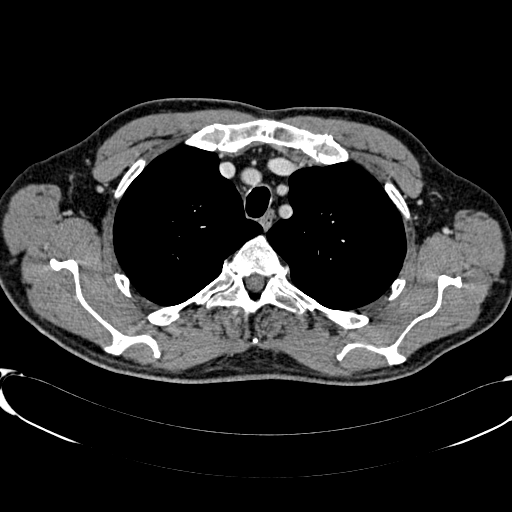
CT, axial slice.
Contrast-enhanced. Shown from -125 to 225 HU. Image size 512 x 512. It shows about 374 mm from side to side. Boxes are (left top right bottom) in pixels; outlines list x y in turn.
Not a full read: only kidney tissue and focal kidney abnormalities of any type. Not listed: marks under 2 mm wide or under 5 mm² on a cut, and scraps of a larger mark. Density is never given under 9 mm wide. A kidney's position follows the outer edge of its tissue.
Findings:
No kidney is on this slice, which lies about 21 cm above the level of the kidneys.